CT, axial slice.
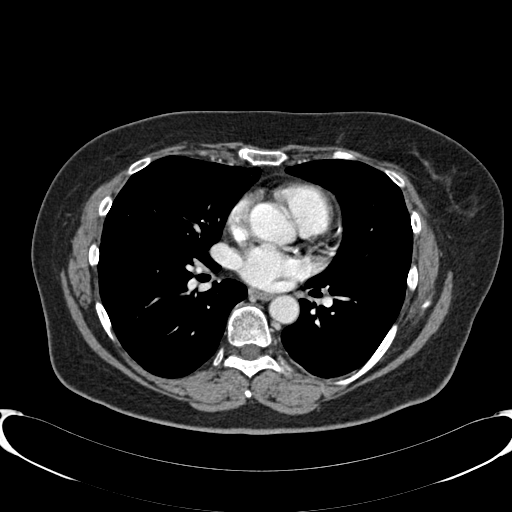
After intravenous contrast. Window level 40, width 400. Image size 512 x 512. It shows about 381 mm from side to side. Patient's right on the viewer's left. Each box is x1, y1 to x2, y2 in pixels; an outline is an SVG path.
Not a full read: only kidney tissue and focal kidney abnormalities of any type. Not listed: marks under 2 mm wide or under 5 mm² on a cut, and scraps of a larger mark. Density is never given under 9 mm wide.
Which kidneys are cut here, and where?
No kidney is on this slice, which lies roughly 13 cm above the level of the kidneys.
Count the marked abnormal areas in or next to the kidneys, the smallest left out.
None.